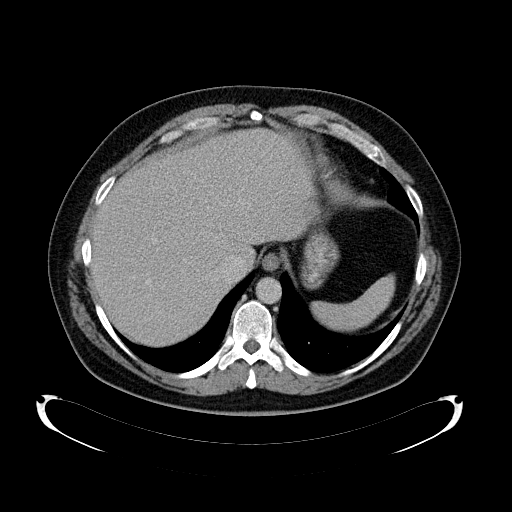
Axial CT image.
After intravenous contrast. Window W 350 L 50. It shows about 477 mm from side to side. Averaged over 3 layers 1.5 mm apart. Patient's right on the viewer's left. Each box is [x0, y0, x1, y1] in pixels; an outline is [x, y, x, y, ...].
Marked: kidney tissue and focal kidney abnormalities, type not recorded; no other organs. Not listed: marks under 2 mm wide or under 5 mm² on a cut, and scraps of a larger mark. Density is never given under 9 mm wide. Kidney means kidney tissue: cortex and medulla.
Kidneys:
No kidney is on this slice, which lies roughly 5 cm above the level of the kidneys.